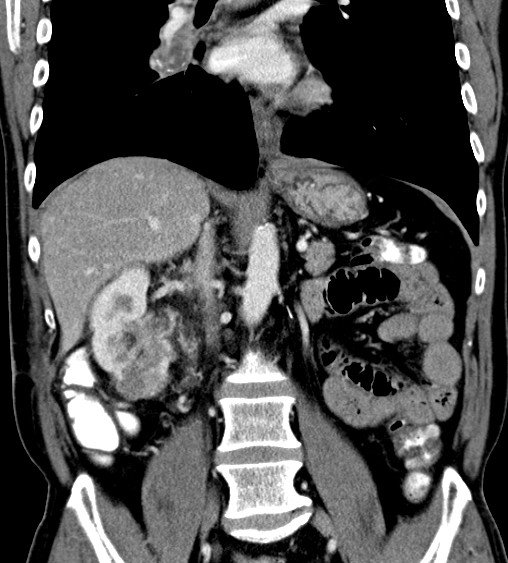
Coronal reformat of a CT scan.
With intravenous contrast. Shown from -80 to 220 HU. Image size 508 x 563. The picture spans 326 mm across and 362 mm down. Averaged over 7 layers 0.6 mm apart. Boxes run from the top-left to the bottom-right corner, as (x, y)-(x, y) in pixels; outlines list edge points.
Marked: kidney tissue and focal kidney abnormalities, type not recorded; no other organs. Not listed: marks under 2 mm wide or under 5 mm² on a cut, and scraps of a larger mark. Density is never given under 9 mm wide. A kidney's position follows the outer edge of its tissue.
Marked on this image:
Right kidney tissue: outline (131, 267) (140, 267) (147, 274) (148, 289) (144, 296) (146, 303) (144, 313) (144, 325) (149, 330) (155, 329) (160, 331) (160, 338) (162, 340) (168, 341) (171, 344) (171, 360) (168, 370) (168, 379) (154, 370) (157, 366) (157, 363) (154, 359) (160, 356) (160, 353) (145, 353) (137, 357) (123, 370) (122, 379) (115, 379) (98, 362) (93, 350) (94, 336) (92, 329) (92, 307) (95, 298) (106, 288) (118, 274). The left kidney is not seen on this cut.
| Finding and side | Description | Size on this cut | Attenuation | Position |
|---|---|---|---|---|
| abnormality, right kidney | - | 37 x 27 mm | mean about 80 HU, lower than the kidney tissue beside it (about 110 HU) | (112, 351)-(167, 400) |
| abnormality, right kidney | - | 9 x 5 mm | - | (115, 354)-(131, 363) |